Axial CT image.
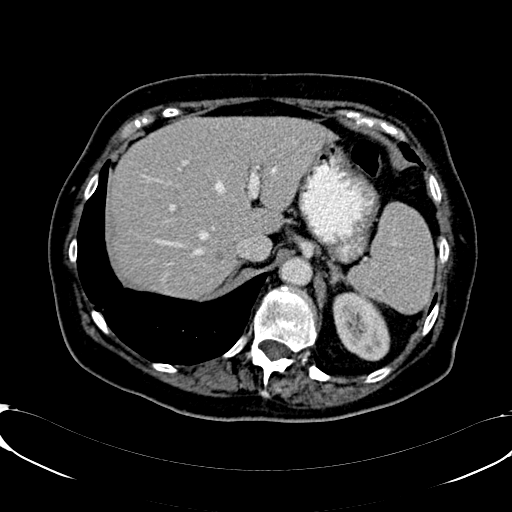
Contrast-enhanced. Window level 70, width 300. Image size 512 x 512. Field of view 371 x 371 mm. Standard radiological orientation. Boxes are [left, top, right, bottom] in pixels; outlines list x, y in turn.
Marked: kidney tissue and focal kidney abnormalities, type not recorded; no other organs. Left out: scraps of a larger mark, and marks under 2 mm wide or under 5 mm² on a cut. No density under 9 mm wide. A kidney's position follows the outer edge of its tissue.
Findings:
The right kidney is not seen on this cut. The left renal parenchyma is at [330, 291, 392, 362], at the level of its upper third.
The left kidney shows no marked focal lesion here.